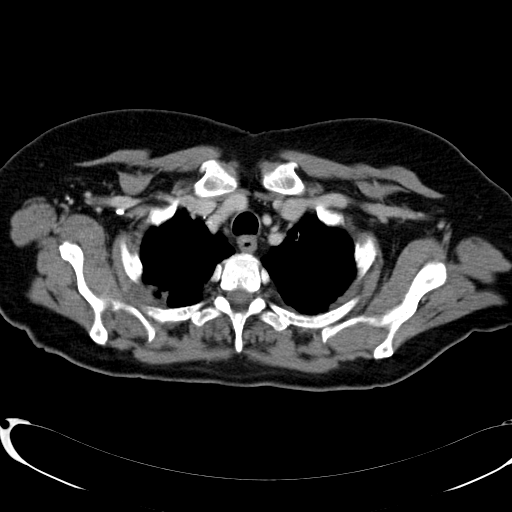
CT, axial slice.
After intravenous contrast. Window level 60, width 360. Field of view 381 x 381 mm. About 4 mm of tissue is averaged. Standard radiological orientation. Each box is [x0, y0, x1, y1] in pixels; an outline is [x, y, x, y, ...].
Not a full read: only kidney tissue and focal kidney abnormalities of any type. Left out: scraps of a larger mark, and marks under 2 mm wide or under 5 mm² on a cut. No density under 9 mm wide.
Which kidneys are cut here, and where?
This slice is about 22 cm above the level of the kidneys and shows no kidney.
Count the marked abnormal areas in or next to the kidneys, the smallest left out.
None.